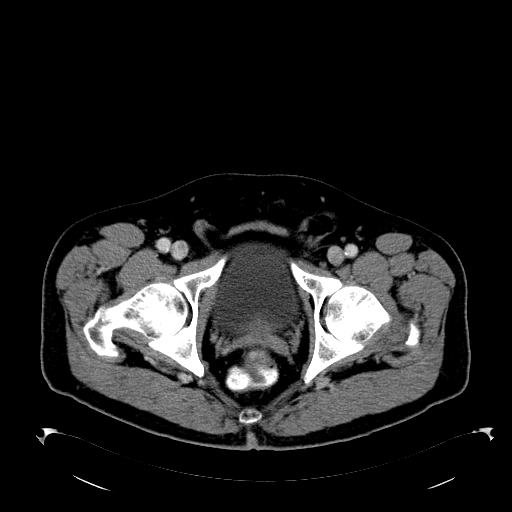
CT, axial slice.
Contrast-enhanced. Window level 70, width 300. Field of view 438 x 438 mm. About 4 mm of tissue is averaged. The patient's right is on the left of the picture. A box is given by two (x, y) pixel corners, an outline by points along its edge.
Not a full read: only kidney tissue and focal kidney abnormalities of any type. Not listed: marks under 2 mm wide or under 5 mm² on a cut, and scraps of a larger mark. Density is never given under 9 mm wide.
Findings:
The slice lies below the level of the kidneys, by roughly 17 cm; no kidney tissue is cut.